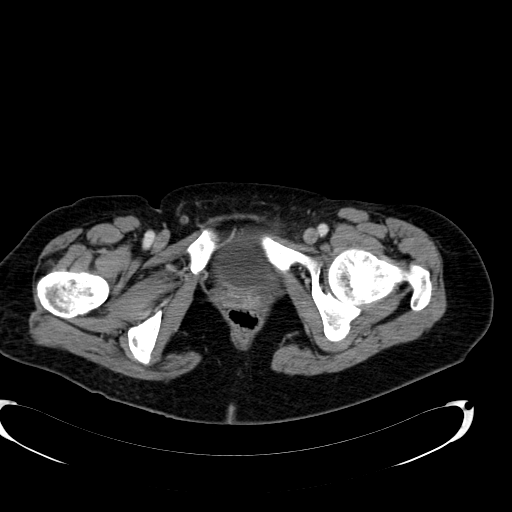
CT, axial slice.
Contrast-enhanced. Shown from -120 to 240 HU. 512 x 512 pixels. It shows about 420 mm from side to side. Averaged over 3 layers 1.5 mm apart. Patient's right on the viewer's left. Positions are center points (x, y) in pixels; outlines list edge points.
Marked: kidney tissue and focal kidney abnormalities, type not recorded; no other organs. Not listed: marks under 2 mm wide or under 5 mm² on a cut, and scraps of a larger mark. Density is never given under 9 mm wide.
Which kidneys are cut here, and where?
This slice is roughly 21 cm below the level of the kidneys and shows no kidney.
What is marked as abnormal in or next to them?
None.